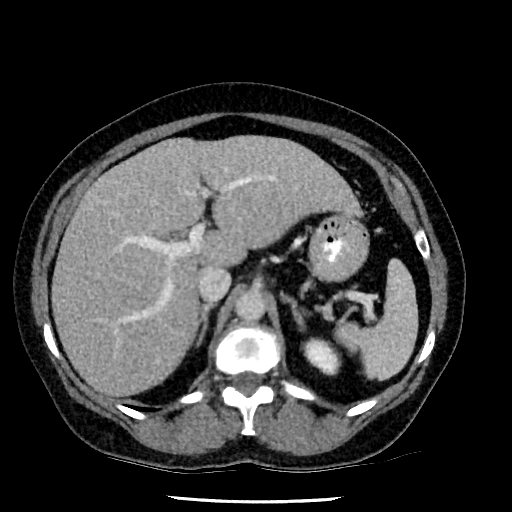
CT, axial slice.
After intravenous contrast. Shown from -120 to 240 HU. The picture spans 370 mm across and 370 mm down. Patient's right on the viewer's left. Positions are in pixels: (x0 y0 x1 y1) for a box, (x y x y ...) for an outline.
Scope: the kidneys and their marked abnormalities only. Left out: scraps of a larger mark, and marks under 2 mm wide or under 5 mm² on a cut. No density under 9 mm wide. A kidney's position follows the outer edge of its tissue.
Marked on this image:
The right kidney is not seen on this cut. Left kidney tissue: outline (310 340 321 340 326 343 333 350 339 359 339 367 335 372 329 374 327 372 325 372 315 364 312 363 307 357 305 354 305 345), cut through its upper third.
The left kidney shows no marked focal lesion here.